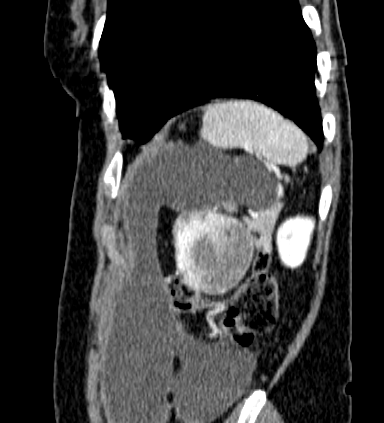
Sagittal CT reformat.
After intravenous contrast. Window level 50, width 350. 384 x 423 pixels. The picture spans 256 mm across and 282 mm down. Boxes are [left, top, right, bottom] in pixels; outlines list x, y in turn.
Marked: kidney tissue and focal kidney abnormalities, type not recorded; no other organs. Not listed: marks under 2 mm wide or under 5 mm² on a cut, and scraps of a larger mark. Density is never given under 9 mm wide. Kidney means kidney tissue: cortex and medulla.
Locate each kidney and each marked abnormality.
Left kidney tissue: [275, 214, 315, 270].
No focal abnormality is marked in the left kidney on this image.